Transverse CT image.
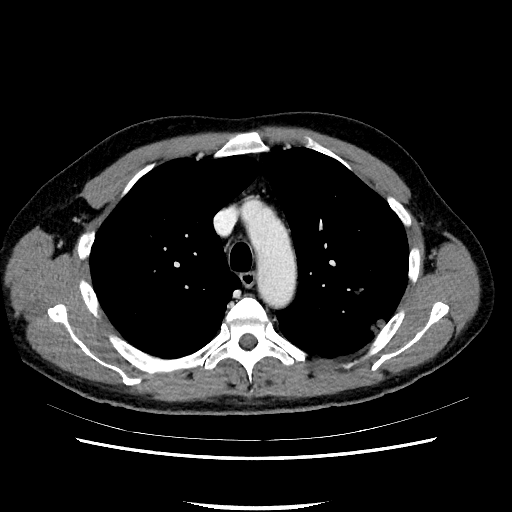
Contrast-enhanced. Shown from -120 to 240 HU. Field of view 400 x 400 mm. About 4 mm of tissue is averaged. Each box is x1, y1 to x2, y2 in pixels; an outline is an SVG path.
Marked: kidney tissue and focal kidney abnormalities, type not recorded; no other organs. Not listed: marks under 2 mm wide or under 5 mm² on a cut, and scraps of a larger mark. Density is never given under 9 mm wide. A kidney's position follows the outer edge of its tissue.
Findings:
This slice is roughly 19 cm above the level of the kidneys and shows no kidney.